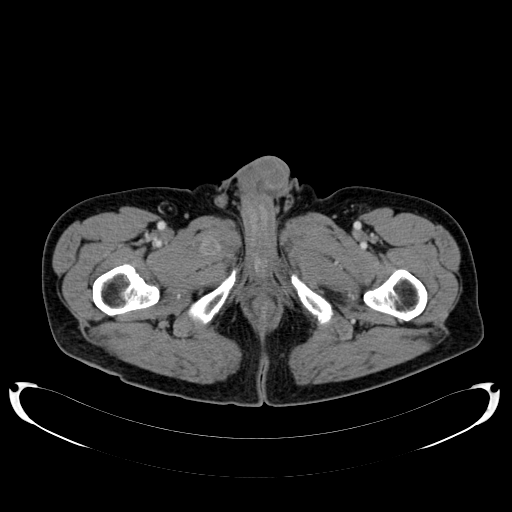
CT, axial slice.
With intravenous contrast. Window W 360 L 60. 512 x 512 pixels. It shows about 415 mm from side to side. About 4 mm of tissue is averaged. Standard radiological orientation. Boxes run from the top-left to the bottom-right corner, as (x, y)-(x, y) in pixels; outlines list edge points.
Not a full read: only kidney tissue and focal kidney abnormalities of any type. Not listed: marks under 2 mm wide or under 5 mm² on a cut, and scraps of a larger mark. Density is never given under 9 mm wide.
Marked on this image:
This slice is roughly 25 cm below the level of the kidneys and shows no kidney.